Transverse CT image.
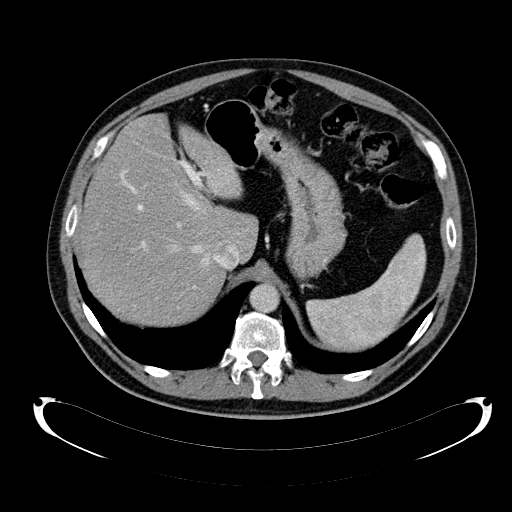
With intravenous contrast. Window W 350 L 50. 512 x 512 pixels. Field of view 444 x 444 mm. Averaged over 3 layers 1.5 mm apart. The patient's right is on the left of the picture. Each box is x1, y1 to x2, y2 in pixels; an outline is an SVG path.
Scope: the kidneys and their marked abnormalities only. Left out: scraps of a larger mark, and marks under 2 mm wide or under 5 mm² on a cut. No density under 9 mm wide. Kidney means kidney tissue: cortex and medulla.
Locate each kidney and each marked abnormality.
This slice is roughly 3 cm above the level of the kidneys and shows no kidney.